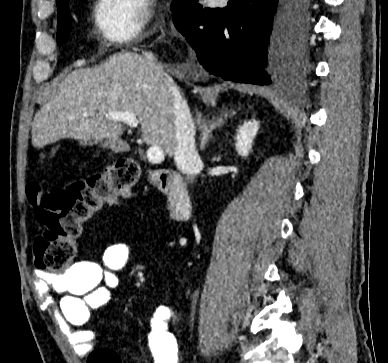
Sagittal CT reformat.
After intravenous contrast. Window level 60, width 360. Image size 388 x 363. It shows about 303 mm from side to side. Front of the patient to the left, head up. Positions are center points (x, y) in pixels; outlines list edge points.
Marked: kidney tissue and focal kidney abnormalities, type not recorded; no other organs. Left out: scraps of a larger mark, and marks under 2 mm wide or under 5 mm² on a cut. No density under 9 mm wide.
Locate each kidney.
Right kidney tissue: outline (248, 121) (254, 121) (257, 123) (257, 131) (252, 142) (251, 150) (249, 152) (248, 156) (244, 157) (240, 155) (238, 152) (237, 149) (237, 135) (239, 132) (239, 129).
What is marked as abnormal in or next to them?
The right kidney shows no marked focal lesion here.